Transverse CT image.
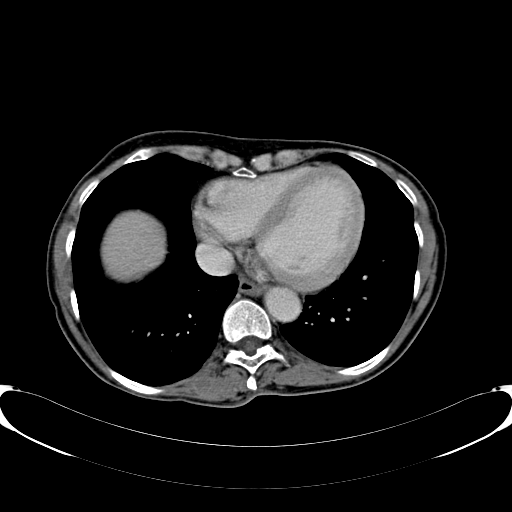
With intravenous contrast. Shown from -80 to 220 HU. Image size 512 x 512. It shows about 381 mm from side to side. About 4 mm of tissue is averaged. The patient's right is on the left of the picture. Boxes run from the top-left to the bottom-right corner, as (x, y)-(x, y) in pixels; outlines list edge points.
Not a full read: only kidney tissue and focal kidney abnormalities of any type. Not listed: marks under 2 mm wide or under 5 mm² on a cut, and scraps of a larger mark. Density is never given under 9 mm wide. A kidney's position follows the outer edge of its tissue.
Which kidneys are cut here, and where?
No kidney is on this slice, which lies about 6 cm above the level of the kidneys.
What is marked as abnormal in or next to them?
None.